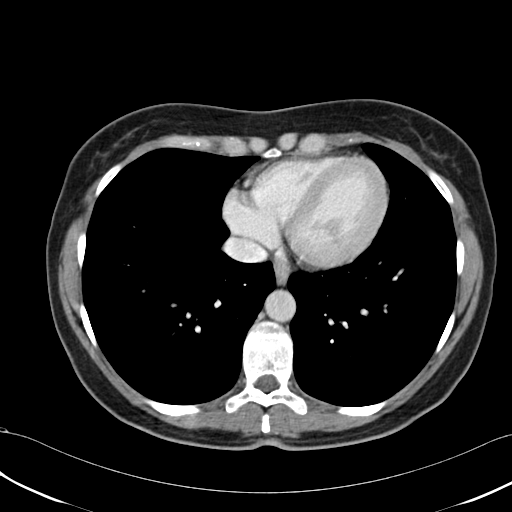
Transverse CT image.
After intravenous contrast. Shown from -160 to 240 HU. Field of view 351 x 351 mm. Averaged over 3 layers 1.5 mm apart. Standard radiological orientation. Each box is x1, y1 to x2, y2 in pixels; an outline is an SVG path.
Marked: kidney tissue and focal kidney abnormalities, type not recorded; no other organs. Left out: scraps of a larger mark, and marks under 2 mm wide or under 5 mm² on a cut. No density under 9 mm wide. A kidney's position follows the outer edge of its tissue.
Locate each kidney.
The slice lies above the level of the kidneys, by about 6 cm; no kidney tissue is cut.
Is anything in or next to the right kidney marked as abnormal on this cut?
No.
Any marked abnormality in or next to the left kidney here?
No.